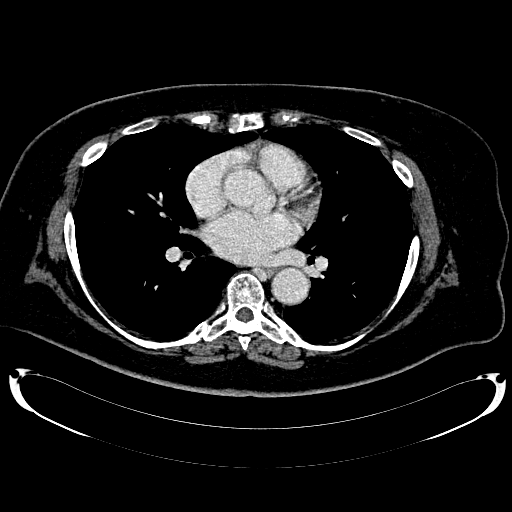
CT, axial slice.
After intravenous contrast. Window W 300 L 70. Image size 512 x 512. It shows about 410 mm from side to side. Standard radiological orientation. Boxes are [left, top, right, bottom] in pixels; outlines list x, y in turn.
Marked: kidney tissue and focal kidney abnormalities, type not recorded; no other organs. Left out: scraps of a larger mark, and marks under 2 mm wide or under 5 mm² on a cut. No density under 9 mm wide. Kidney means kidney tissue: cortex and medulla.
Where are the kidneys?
This slice is about 17 cm above the level of the kidney and shows no kidney.
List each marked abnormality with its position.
None.